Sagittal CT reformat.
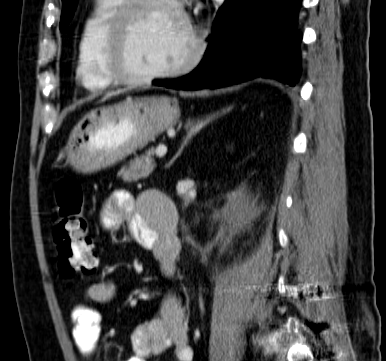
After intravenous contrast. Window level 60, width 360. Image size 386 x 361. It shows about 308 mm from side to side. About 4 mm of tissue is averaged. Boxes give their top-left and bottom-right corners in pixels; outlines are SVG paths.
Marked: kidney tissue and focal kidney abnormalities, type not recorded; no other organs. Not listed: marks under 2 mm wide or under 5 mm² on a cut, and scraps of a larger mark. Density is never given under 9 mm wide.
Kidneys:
No left kidney tissue is outlined on this cut, only the focal abnormality.
| Finding and side | Description | Size on this cut | Attenuation | Position |
|---|---|---|---|---|
| focal abnormality, left kidney | - | 37 x 30 mm | average density 25 HU | x1=214 y1=188 x2=256 y2=234 |